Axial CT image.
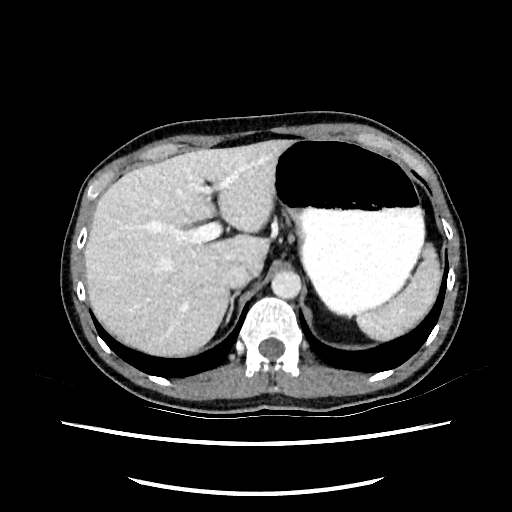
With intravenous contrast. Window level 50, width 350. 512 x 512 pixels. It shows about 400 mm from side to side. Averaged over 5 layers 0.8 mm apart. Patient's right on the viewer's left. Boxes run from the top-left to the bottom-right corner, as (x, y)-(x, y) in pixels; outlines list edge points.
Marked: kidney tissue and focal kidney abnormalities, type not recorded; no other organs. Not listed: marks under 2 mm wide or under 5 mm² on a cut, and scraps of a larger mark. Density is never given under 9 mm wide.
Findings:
This slice is less than 3 cm above the level of the kidneys and shows no kidney.